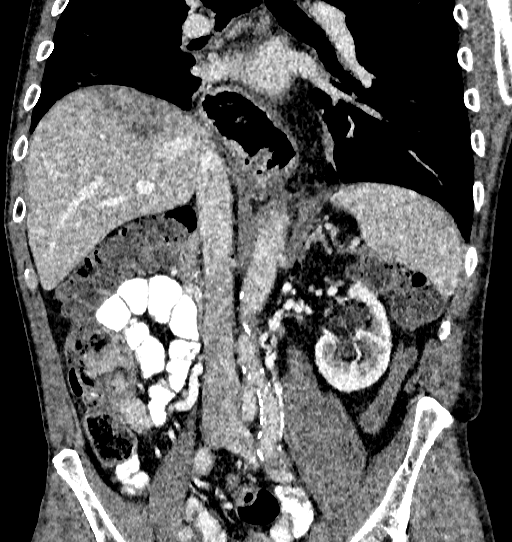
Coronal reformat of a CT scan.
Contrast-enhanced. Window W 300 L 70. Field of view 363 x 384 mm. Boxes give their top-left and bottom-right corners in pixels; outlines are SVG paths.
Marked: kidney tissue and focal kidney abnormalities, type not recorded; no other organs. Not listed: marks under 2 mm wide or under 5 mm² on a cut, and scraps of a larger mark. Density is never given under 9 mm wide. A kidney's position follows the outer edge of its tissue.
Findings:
The right kidney is not seen on this cut. The left renal parenchyma is at x1=314 y1=283 x2=393 y2=395.
No focal abnormality is marked in the left kidney on this image.